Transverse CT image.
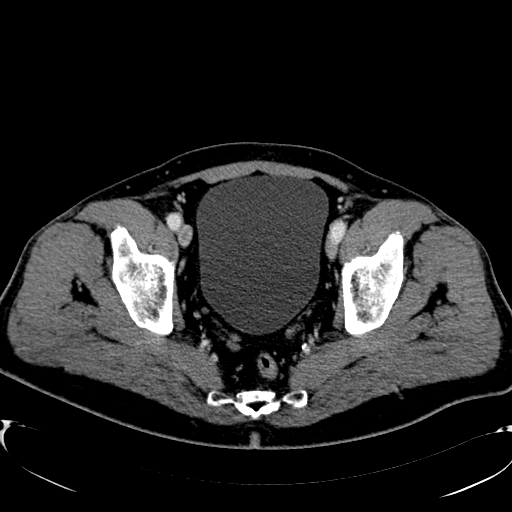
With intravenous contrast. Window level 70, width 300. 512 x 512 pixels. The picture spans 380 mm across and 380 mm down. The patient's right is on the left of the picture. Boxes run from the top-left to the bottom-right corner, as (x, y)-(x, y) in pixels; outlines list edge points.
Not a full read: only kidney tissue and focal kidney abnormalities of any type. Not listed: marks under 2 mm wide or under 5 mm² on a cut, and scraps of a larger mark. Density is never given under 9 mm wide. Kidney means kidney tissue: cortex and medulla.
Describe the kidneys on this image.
The slice lies below the level of the kidney, by roughly 15 cm; no kidney tissue is cut.